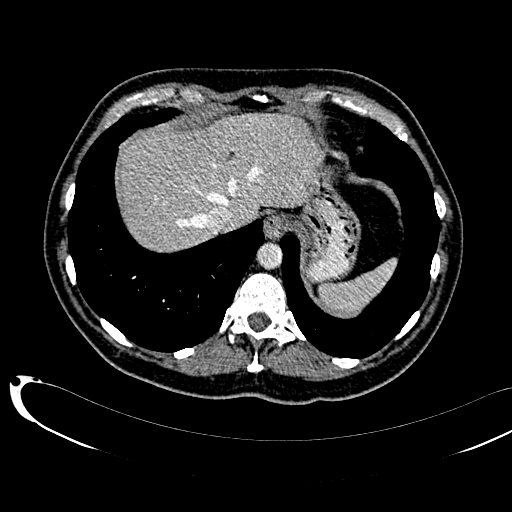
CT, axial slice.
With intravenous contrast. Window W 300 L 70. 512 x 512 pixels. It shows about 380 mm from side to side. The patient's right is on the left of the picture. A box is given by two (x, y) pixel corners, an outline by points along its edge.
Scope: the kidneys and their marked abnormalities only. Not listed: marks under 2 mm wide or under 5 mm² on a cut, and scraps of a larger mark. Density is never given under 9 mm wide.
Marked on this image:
This slice is roughly 3 cm above the level of the kidneys and shows no kidney.